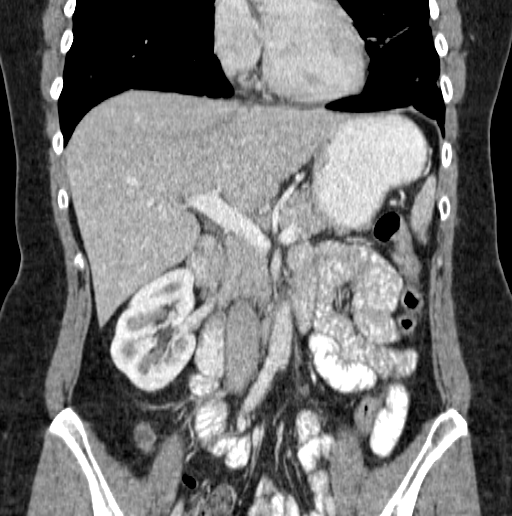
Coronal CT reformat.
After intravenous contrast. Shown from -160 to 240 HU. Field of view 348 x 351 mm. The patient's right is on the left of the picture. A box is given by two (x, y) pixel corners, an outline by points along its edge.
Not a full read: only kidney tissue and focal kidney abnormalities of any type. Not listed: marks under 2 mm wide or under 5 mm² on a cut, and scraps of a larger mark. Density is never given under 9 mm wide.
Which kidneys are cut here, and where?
The right renal parenchyma is at (109, 267)-(198, 393). The left kidney is not seen on this cut.
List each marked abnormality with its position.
The right kidney shows no marked focal lesion here.